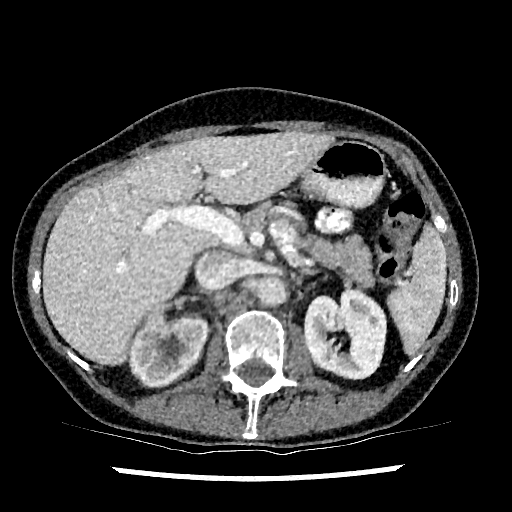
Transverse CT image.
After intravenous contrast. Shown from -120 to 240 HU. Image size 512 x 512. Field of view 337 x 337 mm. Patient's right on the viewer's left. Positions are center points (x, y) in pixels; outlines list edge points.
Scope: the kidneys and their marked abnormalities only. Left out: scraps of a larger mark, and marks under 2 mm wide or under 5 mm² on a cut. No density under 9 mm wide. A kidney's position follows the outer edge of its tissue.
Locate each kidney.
Right kidney tissue: outline (155, 311) (161, 311) (163, 313) (164, 320) (168, 325) (175, 324) (176, 322) (190, 318) (195, 318) (193, 320) (194, 321) (195, 321) (196, 319) (201, 319) (202, 321) (207, 322) (208, 325) (208, 339) (204, 345) (204, 351) (202, 352) (202, 357) (199, 360) (199, 362) (187, 374) (183, 375) (179, 380) (174, 381) (172, 384) (168, 384) (167, 386) (163, 387) (146, 386) (145, 384) (141, 383) (140, 379) (135, 377) (134, 373) (132, 372) (131, 366) (131, 343) (133, 342) (139, 328) (145, 324) (151, 313), at the level of its upper pole. Left kidney tissue: outline (346, 290) (357, 290) (358, 292) (365, 293) (369, 298) (371, 298) (373, 301) (377, 302) (380, 305) (384, 315) (386, 316) (387, 330) (386, 343) (384, 344) (383, 359) (381, 360) (380, 366) (378, 367) (377, 371) (371, 377) (364, 378) (363, 380) (351, 380) (350, 378) (340, 377) (339, 375) (334, 374) (333, 372) (325, 371) (324, 369) (322, 369) (311, 356) (310, 350) (307, 346) (307, 341) (304, 337) (304, 324) (307, 320) (308, 308) (313, 303) (314, 299) (321, 296) (328, 296) (329, 298) (333, 299) (336, 302) (337, 306) (339, 308) (342, 304) (343, 293).
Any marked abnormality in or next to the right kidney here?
No. No focal lesion is recorded in the right kidney on this cut.
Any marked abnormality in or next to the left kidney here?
No. No focal lesion is recorded in the left kidney on this cut.